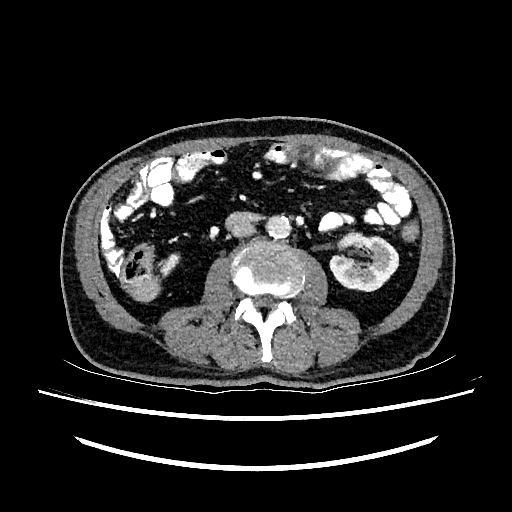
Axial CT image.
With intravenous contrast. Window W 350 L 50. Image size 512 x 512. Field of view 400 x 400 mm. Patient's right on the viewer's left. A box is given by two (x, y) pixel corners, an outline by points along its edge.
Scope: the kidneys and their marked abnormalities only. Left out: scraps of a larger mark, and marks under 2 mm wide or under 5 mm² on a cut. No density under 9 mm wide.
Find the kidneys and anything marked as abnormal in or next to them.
Right kidney (158, 252)-(180, 278), cut through its lower pole. Left kidney tissue: in two parts, outline (364, 236) (379, 236) (387, 239) (397, 250) (399, 257) (399, 267) (394, 276) (379, 289) (371, 292) (357, 291) (355, 289) (345, 288) (337, 280) (329, 266) (331, 257) (334, 255) (340, 255) (345, 257) (347, 261) (354, 262) (359, 268) (369, 268) (373, 264) (374, 259) (372, 251) (369, 248) (364, 247) and outline (351, 232) (365, 232) (366, 234) (363, 236) (363, 246) (359, 238) (358, 240) (358, 242) (356, 239) (355, 240) (355, 248) (351, 246) (349, 246) (344, 250) (339, 250) (336, 247) (339, 239).
No focal lesion is recorded in either kidney on this cut.